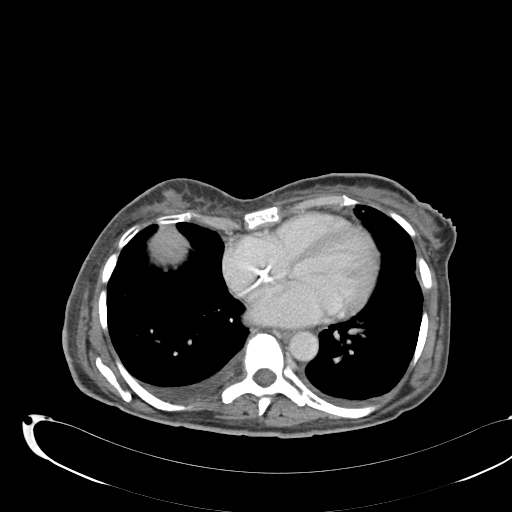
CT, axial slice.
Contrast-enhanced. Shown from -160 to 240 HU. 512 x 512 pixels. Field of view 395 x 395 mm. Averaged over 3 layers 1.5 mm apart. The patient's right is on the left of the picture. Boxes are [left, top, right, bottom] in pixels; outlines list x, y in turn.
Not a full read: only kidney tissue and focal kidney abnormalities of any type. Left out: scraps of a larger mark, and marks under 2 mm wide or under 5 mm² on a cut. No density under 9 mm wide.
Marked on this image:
No kidney is on this slice, which lies about 7 cm above the level of the kidneys.